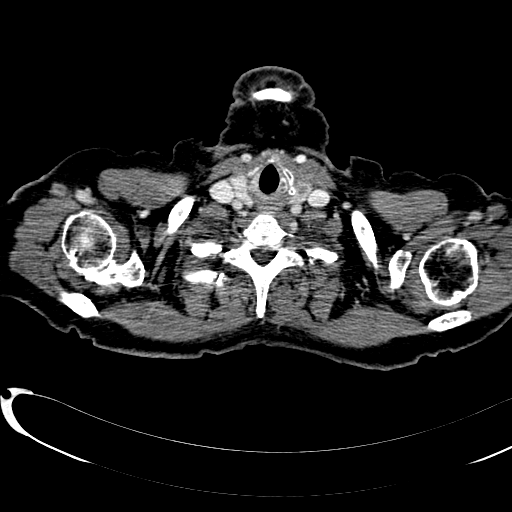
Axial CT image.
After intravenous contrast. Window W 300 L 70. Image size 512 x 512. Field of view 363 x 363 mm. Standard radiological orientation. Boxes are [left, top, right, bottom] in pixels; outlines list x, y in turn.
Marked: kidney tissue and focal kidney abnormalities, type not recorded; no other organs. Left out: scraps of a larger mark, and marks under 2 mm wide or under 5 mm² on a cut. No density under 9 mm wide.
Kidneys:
The slice lies above the level of the kidneys, by about 26 cm; no kidney tissue is cut.